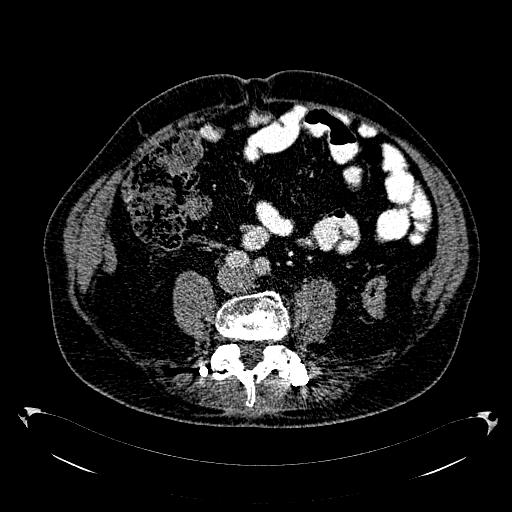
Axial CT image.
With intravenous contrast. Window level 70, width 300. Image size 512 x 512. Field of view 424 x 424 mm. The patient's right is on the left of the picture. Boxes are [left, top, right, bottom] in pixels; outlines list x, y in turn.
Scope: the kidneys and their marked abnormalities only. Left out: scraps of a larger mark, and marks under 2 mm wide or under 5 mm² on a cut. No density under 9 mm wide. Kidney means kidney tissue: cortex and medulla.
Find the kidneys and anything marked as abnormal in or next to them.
The slice lies below the level of the kidney, by about 3 cm; no kidney tissue is cut.